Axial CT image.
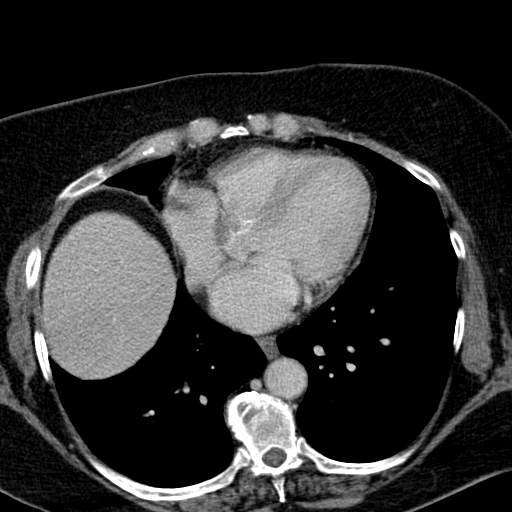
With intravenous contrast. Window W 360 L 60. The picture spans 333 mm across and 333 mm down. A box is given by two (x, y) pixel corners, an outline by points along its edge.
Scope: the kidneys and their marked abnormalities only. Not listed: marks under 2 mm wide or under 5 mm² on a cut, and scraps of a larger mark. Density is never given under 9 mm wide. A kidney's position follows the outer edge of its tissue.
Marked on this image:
This slice is about 9 cm above the level of the kidneys and shows no kidney.